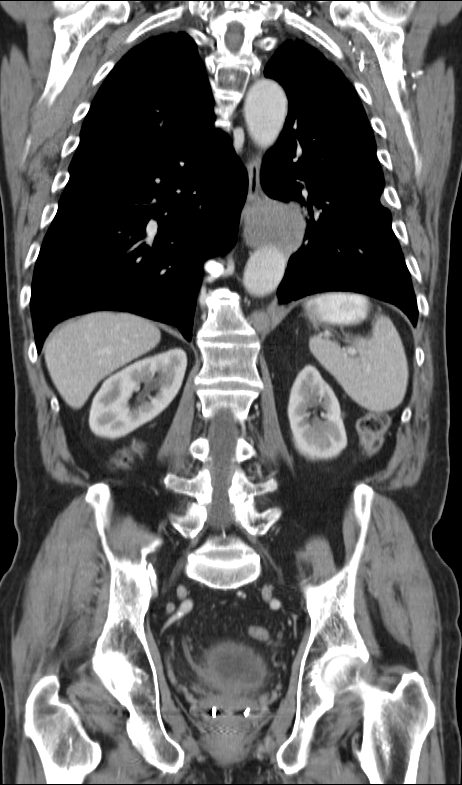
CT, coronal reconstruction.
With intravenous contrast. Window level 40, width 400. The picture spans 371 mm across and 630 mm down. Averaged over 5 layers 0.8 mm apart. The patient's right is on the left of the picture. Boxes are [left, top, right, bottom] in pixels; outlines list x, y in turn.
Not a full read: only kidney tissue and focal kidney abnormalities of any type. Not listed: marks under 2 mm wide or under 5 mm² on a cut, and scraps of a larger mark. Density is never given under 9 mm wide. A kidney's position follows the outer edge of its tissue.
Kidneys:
The right renal parenchyma is at [87, 346, 189, 441]. The left renal parenchyma is at [286, 362, 349, 462].
No focal abnormality is marked in the left kidney on this image.